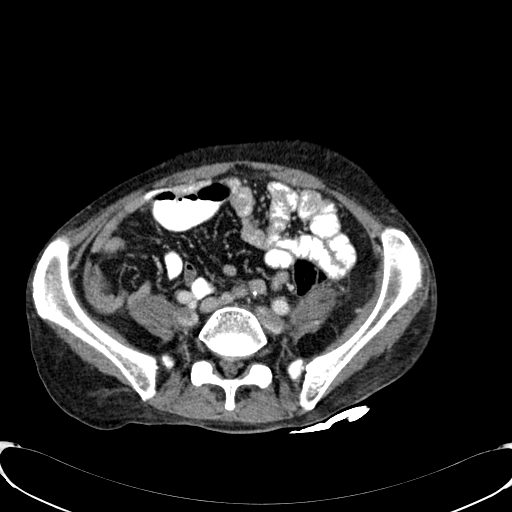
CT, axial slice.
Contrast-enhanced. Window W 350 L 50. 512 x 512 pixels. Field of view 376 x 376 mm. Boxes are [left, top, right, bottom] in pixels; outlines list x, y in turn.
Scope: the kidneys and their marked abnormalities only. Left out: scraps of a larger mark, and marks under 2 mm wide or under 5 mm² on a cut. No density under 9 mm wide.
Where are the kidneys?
No kidney is on this slice, which lies roughly 6 cm below the level of the kidneys.
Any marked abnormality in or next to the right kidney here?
No.
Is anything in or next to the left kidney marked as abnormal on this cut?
No.